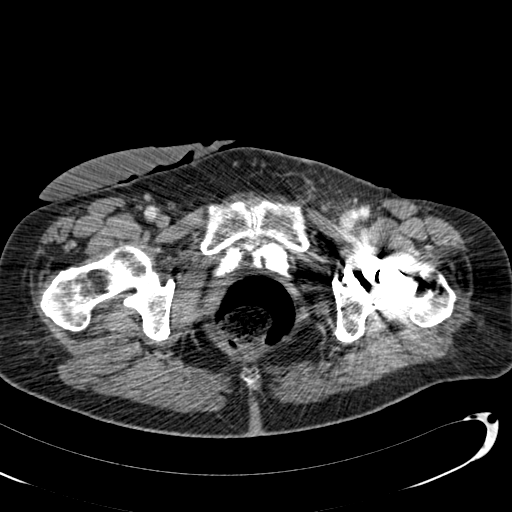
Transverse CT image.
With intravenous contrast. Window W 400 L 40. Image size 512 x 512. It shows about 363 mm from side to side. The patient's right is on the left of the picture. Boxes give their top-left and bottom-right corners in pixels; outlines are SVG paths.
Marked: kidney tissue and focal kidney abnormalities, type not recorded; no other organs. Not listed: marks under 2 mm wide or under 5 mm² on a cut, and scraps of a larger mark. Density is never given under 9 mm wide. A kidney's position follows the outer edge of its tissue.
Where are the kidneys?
This slice is roughly 15 cm below the level of the kidneys and shows no kidney.
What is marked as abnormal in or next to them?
None.